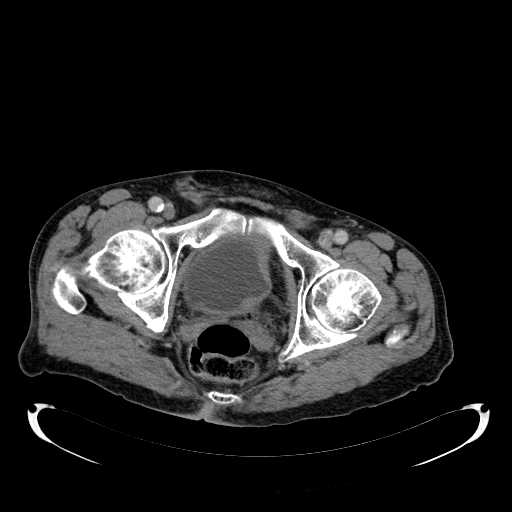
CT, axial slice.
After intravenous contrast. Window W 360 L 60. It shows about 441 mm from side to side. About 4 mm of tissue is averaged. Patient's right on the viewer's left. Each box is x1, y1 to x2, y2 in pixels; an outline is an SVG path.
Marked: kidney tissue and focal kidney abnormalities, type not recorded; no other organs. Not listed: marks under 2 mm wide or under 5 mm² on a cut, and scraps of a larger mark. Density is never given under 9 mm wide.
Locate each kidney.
The slice lies below the level of the kidneys, by about 13 cm; no kidney tissue is cut.
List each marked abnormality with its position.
None.